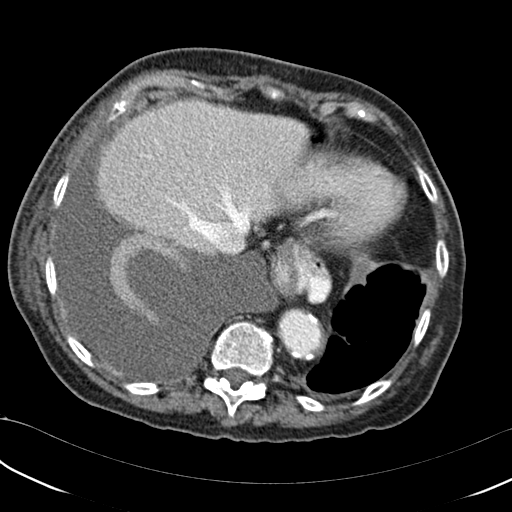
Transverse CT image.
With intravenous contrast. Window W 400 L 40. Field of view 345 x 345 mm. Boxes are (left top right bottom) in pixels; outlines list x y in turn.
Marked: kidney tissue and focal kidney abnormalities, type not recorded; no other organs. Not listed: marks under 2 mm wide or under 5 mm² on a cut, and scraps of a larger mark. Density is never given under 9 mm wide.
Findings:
This slice is about 3 cm above the level of the kidney and shows no kidney.